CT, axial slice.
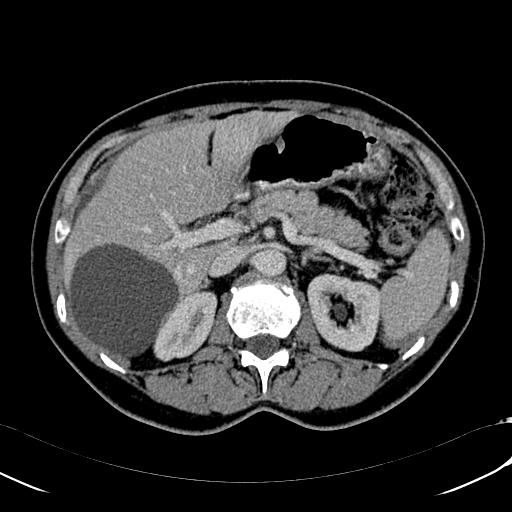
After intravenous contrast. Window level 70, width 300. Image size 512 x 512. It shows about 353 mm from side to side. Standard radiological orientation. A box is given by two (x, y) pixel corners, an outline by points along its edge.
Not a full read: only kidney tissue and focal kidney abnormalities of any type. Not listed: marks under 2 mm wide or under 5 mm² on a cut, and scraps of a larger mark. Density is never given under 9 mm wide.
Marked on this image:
Right kidney (153, 291)-(219, 363), at the level of its upper pole. Left kidney tissue: (306, 273)-(381, 353), cut through its upper pole.
No focal abnormality is recorded in either kidney on this cut.